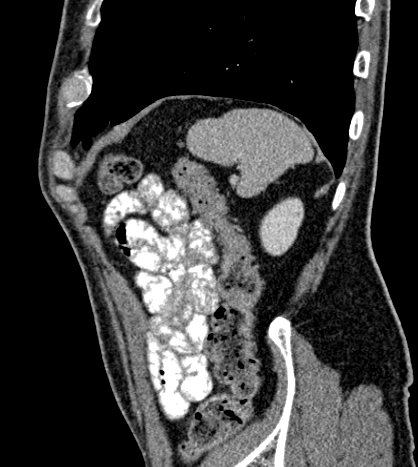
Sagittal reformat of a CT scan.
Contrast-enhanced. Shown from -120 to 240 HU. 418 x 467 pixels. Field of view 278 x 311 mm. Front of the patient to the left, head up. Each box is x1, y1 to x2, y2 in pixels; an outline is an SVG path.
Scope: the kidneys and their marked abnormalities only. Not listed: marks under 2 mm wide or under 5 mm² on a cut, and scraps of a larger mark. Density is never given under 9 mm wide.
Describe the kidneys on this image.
Left kidney tissue: x1=258 y1=198 x2=305 y2=257.
No focal abnormality is marked in the left kidney on this image.